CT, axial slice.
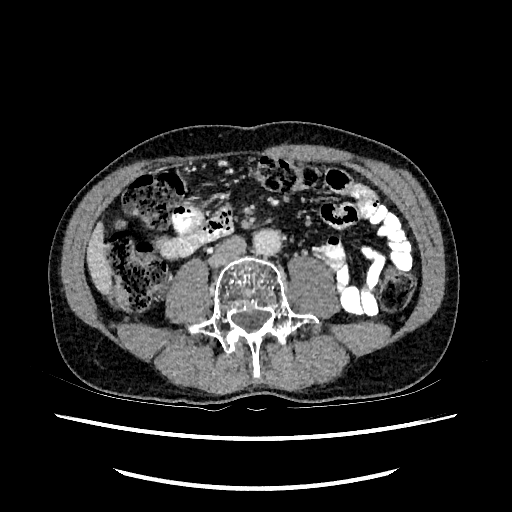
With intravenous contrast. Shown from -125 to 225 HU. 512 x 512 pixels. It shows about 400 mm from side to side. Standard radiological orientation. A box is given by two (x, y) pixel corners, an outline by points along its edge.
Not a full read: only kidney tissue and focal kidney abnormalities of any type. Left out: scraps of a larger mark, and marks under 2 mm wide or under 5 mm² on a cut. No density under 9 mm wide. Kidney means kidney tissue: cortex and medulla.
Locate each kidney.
The slice lies below the level of the kidneys, by less than 3 cm; no kidney tissue is cut.
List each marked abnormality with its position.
None.